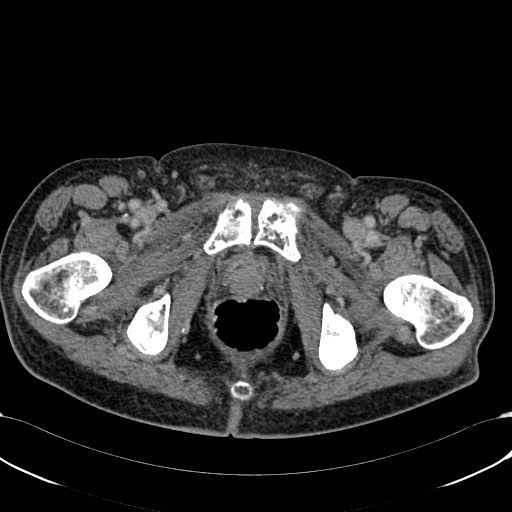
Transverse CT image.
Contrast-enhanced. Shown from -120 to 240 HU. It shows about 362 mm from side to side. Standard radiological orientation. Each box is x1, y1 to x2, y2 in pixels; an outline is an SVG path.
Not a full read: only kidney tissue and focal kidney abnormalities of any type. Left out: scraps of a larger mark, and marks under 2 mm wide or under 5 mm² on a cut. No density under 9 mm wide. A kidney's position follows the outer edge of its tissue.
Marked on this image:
No kidney is on this slice, which lies roughly 19 cm below the level of the kidneys.